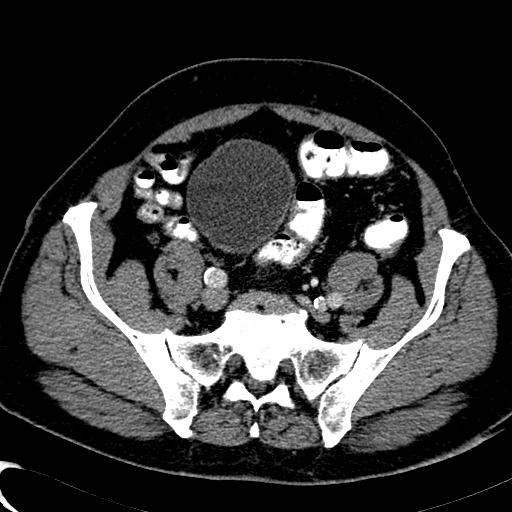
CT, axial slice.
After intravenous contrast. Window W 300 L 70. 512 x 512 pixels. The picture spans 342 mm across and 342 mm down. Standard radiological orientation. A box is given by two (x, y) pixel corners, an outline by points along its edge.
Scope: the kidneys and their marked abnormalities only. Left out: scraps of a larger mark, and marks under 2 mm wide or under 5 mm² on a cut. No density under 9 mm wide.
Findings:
This slice is roughly 6 cm below the level of the kidneys and shows no kidney.